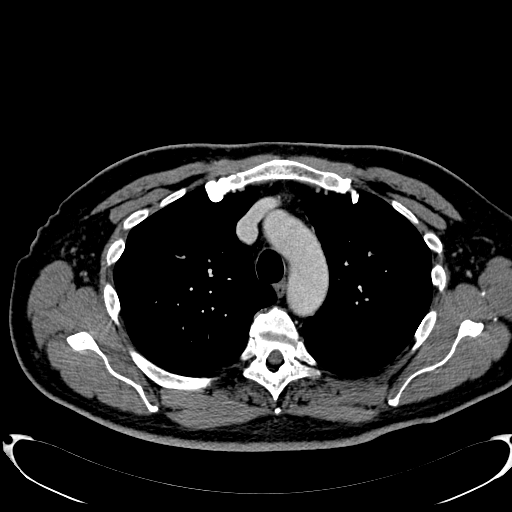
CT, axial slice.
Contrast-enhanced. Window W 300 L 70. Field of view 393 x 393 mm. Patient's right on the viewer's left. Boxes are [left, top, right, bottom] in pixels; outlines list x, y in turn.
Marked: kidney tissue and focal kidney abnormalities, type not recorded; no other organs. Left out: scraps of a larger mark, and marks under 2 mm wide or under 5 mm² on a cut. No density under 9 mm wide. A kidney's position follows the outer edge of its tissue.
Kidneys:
No kidney is on this slice, which lies roughly 22 cm above the level of the kidneys.